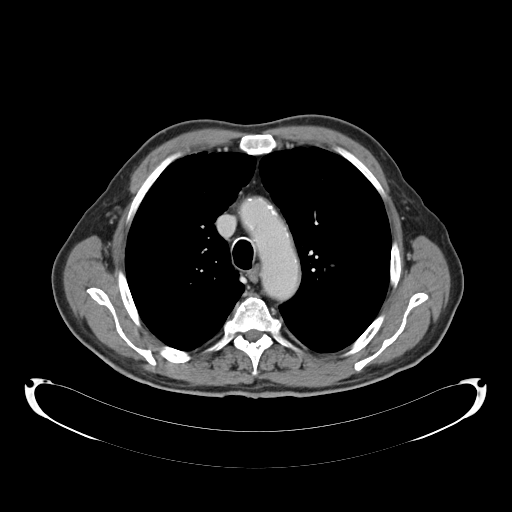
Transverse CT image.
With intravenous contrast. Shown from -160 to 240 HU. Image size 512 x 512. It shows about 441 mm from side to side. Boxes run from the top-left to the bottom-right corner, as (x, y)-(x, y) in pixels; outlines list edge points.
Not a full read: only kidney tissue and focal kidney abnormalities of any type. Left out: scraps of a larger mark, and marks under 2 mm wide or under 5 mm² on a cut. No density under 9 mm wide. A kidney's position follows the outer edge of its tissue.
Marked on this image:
No kidney is on this slice, which lies about 19 cm above the level of the kidneys.